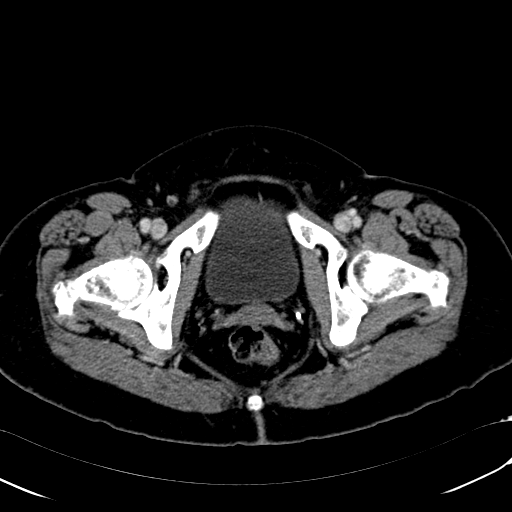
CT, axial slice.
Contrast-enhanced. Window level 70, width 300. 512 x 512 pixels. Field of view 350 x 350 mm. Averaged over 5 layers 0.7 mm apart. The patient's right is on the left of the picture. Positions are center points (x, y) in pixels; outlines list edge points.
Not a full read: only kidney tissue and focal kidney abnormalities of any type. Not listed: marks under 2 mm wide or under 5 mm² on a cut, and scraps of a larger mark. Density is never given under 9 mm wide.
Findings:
The slice lies below the level of the kidneys, by roughly 16 cm; no kidney tissue is cut.